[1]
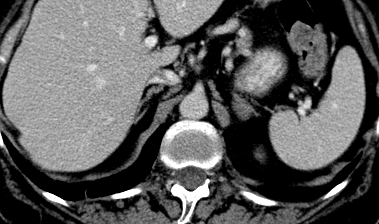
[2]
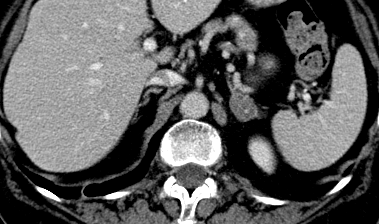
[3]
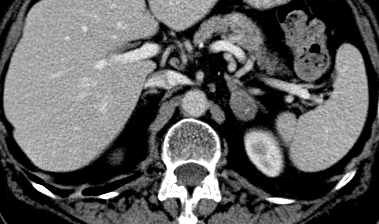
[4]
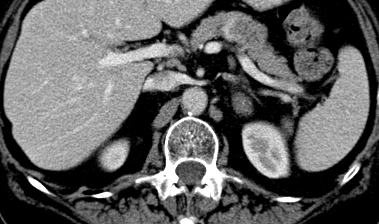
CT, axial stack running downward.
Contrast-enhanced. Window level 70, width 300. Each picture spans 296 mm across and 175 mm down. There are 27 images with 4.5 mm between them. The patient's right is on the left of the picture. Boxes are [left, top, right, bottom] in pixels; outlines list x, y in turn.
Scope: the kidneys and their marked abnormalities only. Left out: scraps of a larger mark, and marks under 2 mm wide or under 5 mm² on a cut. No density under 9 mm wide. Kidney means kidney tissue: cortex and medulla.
The left kidney comes into view on image 2. The right kidney comes into view on image 4.
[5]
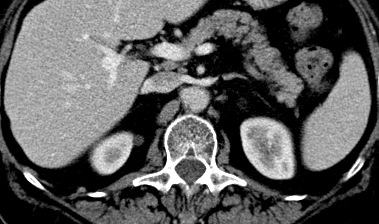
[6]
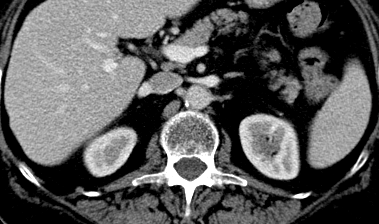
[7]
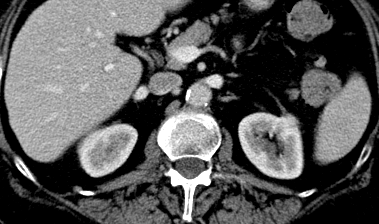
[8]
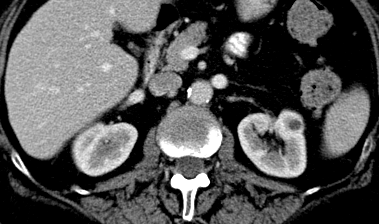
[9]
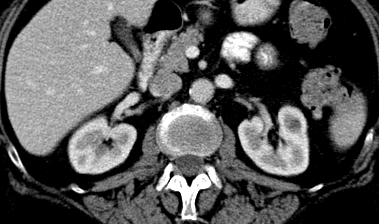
Image 8: right kidney [70, 120, 140, 178] and left kidney [235, 108, 308, 179]. Left renal focal lesion, seen on image 5, [248, 134, 253, 140]; smaller than 5 mm in this plane. The right kidney has a focal lesion of 1.0 x 0.9 cm, anteromedial upper pole, on images 5 to 6, widest on image 5 at [131, 134, 145, 147]. The left kidney has a focal lesion of 1.0 x 0.8 cm, anterolateral part, at the junction of the mid portion and upper pole, on images 8 to 9, widest on image 8 at [287, 118, 302, 131].
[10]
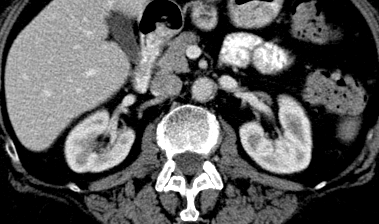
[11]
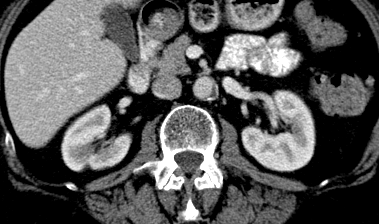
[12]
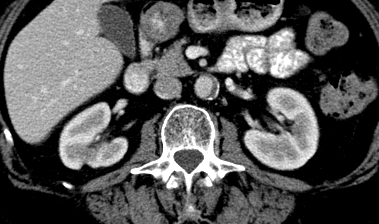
On image 10, right kidney [62, 107, 137, 175] and left kidney [238, 93, 315, 175].
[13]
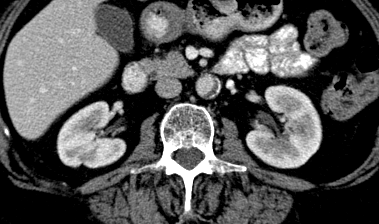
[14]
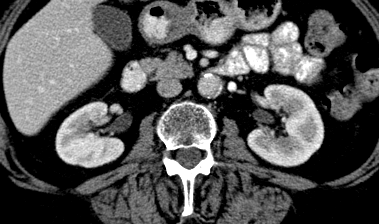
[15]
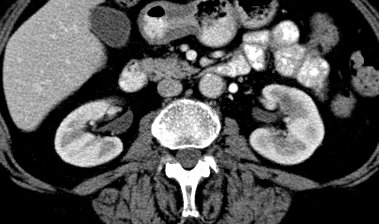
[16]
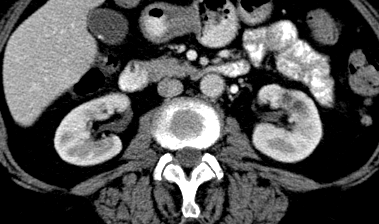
On image 14, right kidney [53, 99, 125, 170] and left kidney [245, 83, 327, 169]. Focal lesion of the left kidney, anterior part, at the junction of the lower pole and mid portion, 0.8 x 0.8 cm, seen from image 15 to 16; on image 16 it is at [281, 92, 293, 104]. Another focal lesion on the left continues beyond image 16.
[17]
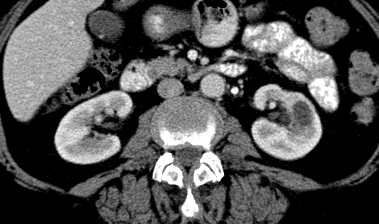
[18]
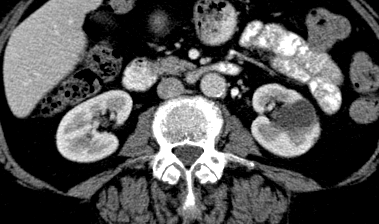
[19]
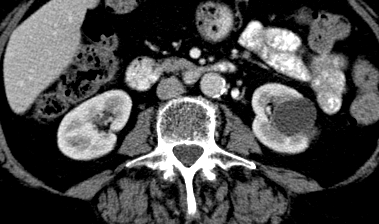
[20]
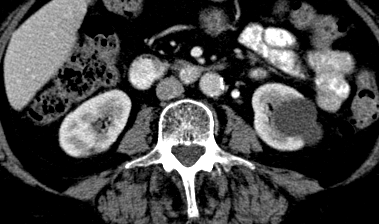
On image 20, right kidney [57, 88, 133, 158] and left kidney outline [268, 83, 281, 83, 282, 85, 293, 88, 302, 96, 298, 98, 293, 97, 276, 109, 274, 116, 274, 125, 278, 132, 287, 137, 301, 138, 304, 142, 306, 142, 307, 145, 305, 147, 298, 150, 279, 150, 265, 143, 257, 134, 254, 125, 255, 114, 252, 107, 252, 96, 260, 86, 266, 85]. 2.0 x 0.6 cm focal lesion of the right kidney, posterior part, at the junction of the lower pole and mid portion, seen on image 20, [89, 150, 98, 156]. The left kidney shows a focal lesion that goes on past image 20.
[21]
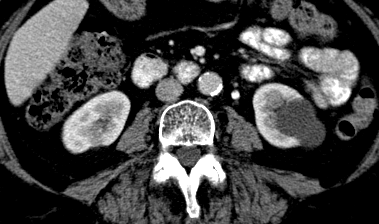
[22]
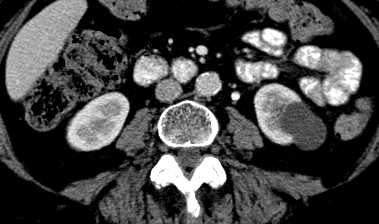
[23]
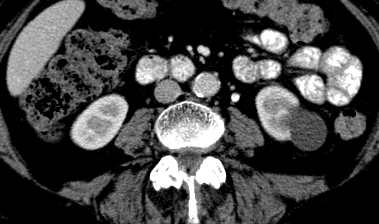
Image 23: right kidney [69, 93, 130, 151] and left kidney outline [271, 86, 277, 86, 285, 89, 295, 96, 299, 103, 298, 106, 291, 106, 288, 110, 289, 114, 287, 116, 287, 123, 291, 140, 280, 141, 275, 139, 266, 131, 262, 125, 259, 113, 257, 111, 256, 98, 264, 88]. A focal lesion on the left continues beyond image 23.
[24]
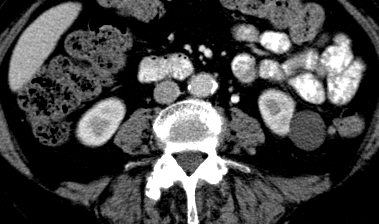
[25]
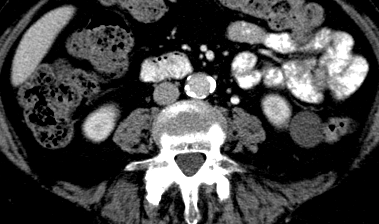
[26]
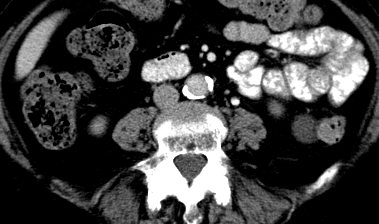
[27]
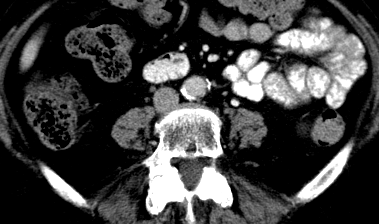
Image 26: right kidney [89, 115, 109, 135] and left kidney [268, 102, 284, 118]. The left kidney has a focal lesion of 4.5 x 3.3 cm, lateral lower pole, on images 16 to 27, widest on image 21 at outline [296, 98, 305, 99, 311, 104, 316, 119, 324, 127, 324, 140, 313, 149, 308, 149, 301, 146, 295, 138, 286, 137, 280, 134, 276, 129, 275, 109, 283, 102]; about 5 HU inside, close to water in density. Left kidney: last seen on image 26. Right kidney: last seen on image 26.
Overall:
The right kidney measures about 11 cm from pole to pole (tissue volume about 150 mL), with two marked focal lesions.
Left kidney: about 12 cm long, about 170 mL of kidney tissue, four marked focal lesions seen on these images.